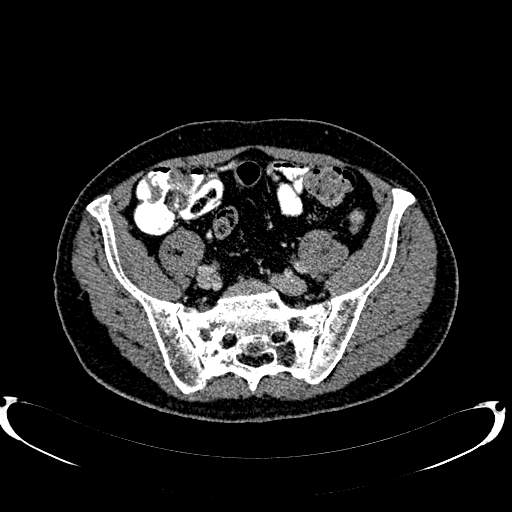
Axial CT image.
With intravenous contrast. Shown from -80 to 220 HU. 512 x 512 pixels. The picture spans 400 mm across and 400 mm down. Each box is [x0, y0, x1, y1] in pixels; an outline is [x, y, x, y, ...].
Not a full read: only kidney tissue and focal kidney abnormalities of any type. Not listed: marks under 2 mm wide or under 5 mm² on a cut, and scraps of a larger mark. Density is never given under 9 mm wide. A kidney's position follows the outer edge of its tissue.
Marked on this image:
No kidney is on this slice, which lies roughly 9 cm below the level of the kidneys.